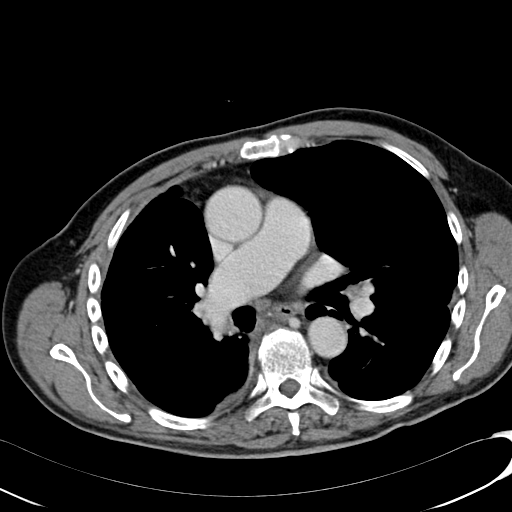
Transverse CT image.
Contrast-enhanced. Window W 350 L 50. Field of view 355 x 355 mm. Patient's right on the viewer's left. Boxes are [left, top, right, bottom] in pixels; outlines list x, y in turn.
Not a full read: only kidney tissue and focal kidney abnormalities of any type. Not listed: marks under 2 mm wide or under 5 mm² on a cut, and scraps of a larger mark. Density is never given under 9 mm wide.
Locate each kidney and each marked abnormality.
No kidney is on this slice, which lies roughly 14 cm above the level of the kidneys.